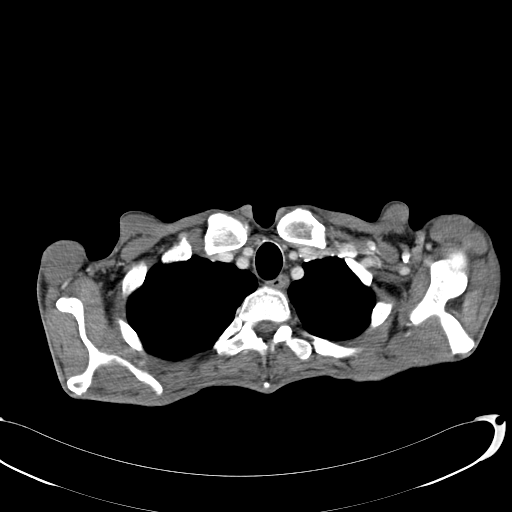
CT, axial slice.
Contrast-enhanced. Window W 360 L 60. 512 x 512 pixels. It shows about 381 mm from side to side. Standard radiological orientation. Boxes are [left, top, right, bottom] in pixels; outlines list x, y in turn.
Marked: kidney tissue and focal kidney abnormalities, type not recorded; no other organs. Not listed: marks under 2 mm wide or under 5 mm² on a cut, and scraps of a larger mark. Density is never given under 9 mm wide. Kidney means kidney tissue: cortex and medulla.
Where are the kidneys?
The slice lies above the level of the kidney, by roughly 30 cm; no kidney tissue is cut.
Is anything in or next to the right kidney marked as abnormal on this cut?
No.
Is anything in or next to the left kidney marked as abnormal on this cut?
No.